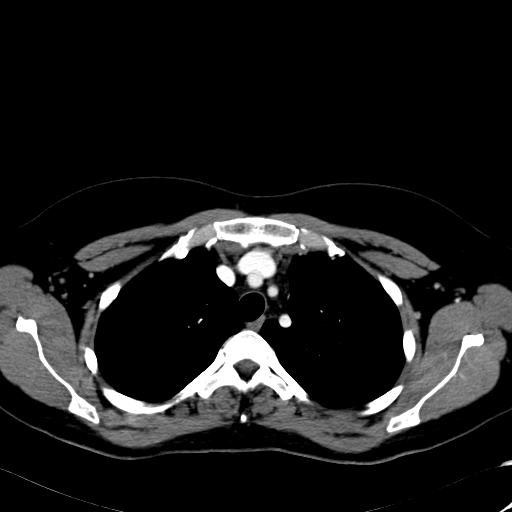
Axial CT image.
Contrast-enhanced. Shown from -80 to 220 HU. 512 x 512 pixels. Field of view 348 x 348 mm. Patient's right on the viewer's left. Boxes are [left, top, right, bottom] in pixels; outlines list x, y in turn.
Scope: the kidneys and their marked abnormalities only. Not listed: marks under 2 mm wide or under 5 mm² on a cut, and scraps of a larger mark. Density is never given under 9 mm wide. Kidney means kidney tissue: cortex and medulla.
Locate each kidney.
No kidney is on this slice, which lies roughly 20 cm above the level of the kidneys.
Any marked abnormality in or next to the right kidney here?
No.
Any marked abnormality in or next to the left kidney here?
No.